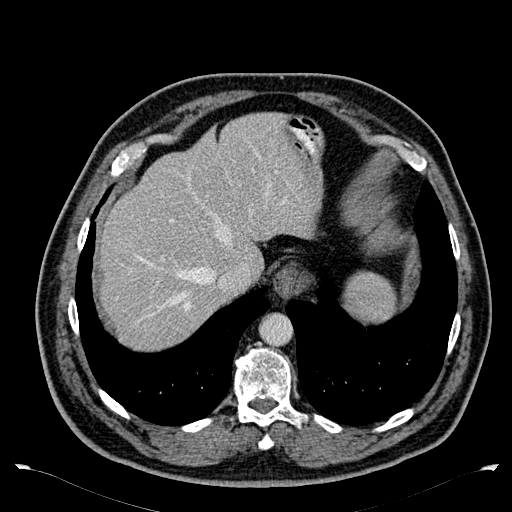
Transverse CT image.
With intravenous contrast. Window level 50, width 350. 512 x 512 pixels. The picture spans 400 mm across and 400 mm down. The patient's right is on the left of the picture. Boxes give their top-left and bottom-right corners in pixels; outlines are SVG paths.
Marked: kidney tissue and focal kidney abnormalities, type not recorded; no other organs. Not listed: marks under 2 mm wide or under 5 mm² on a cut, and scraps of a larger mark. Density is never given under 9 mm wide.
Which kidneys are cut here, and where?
The slice lies above the level of the kidneys, by roughly 3 cm; no kidney tissue is cut.
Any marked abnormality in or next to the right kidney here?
No.
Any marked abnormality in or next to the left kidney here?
No.